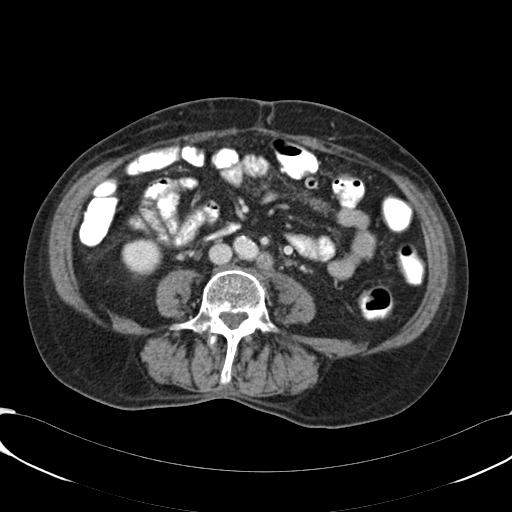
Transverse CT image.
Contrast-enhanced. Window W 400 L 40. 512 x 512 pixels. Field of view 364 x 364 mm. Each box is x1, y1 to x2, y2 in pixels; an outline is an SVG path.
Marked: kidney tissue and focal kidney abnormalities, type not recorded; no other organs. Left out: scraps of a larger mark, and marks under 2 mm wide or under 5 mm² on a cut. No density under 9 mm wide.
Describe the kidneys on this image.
Right kidney tissue: x1=122 y1=241 x2=163 y2=275; the slice crosses its lower pole. No left kidney on this image.
No focal abnormality is marked in the right kidney on this image.